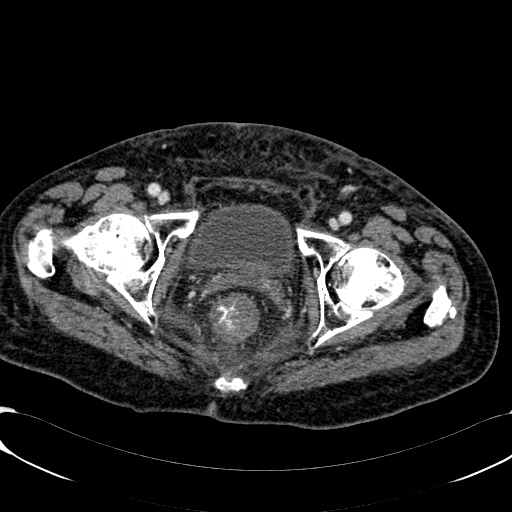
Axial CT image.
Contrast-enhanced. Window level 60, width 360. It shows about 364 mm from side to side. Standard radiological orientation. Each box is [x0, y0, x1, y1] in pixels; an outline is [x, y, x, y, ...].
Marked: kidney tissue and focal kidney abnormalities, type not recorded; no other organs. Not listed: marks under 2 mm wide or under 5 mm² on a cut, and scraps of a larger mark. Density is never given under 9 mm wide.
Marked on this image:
This slice is about 15 cm below the level of the kidneys and shows no kidney.